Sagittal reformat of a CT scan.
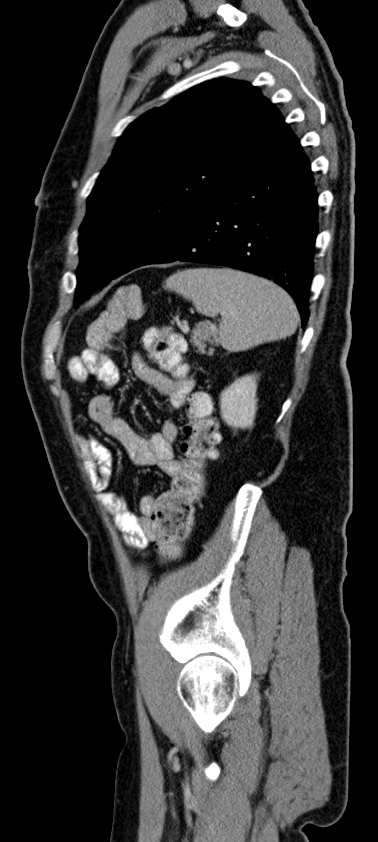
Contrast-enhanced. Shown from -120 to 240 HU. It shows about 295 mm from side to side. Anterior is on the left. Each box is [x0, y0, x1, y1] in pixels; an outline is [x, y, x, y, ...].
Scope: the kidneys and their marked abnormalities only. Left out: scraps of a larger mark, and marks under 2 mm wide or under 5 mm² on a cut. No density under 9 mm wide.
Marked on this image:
Left kidney tissue: outline [242, 378, 251, 378, 255, 380, 257, 384, 256, 390, 258, 395, 258, 409, 256, 416, 251, 424, 246, 427, 237, 429, 230, 426, 222, 418, 220, 413, 220, 395, 227, 387].